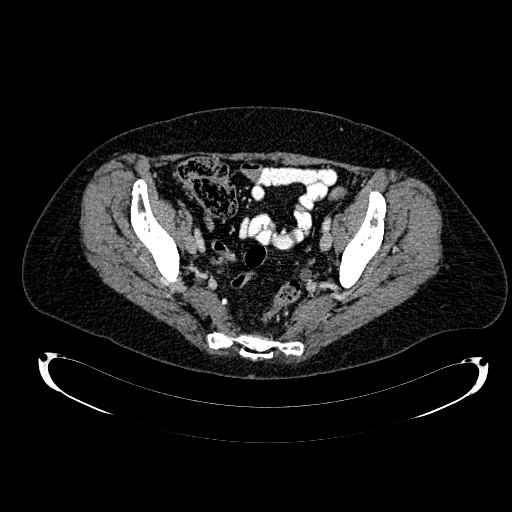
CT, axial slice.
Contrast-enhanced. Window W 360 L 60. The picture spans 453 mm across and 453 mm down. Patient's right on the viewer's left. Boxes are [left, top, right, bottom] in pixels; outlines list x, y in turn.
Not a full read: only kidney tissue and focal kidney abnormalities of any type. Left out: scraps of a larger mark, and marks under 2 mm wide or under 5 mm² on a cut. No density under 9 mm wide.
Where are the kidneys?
This slice is about 10 cm below the level of the kidneys and shows no kidney.
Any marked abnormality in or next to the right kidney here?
No.
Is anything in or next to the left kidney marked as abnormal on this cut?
No.